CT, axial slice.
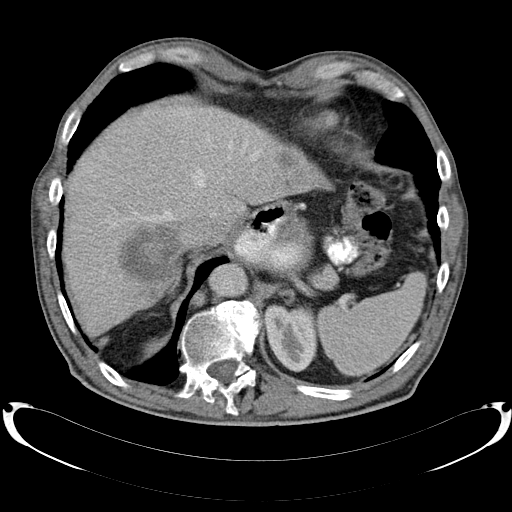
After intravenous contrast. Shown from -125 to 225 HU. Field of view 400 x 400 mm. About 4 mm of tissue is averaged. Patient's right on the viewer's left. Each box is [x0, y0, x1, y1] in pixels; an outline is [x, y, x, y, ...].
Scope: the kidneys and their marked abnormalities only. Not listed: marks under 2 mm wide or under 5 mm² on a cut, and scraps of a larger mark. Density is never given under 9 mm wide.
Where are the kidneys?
The right kidney ends at about this level. Left kidney [263, 304, 318, 373], at the level of its upper pole.
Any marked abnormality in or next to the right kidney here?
No.
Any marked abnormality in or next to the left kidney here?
No. No lesion is recorded in the left kidney on this cut.